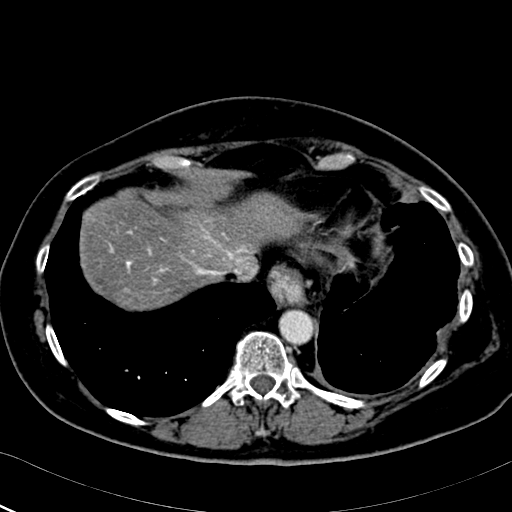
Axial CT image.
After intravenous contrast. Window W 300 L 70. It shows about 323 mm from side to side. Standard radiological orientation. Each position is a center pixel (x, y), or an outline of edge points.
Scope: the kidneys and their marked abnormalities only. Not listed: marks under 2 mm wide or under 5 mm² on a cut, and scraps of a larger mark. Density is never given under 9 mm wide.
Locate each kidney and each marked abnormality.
No kidney is on this slice, which lies roughly 5 cm above the level of the kidneys.